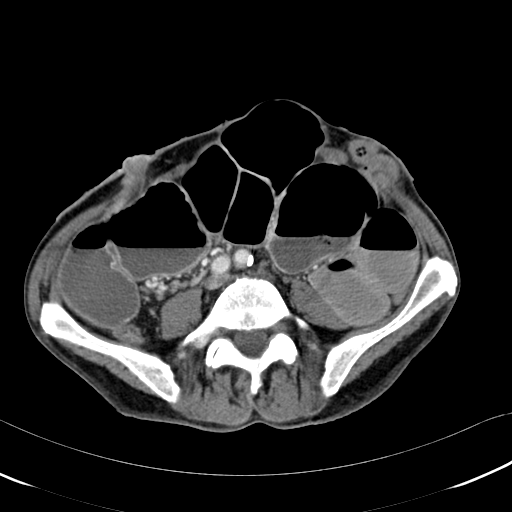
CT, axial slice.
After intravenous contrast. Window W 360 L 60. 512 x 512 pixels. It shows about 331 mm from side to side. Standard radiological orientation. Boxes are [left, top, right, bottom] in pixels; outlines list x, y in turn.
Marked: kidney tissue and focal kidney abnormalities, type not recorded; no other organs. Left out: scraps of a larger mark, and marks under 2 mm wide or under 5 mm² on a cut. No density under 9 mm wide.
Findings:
This slice is about 7 cm below the level of the kidneys and shows no kidney.